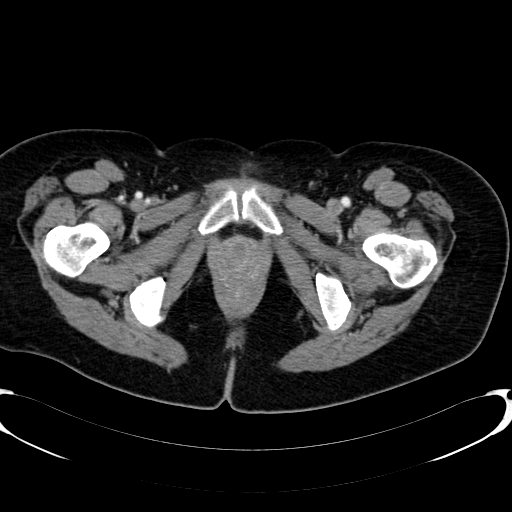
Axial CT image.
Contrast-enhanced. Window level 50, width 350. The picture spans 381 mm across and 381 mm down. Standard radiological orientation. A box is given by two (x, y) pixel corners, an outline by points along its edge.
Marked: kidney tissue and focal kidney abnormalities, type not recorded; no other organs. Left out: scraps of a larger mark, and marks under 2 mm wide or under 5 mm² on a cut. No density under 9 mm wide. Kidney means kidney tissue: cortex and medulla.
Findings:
The slice lies below the level of the kidneys, by roughly 19 cm; no kidney tissue is cut.